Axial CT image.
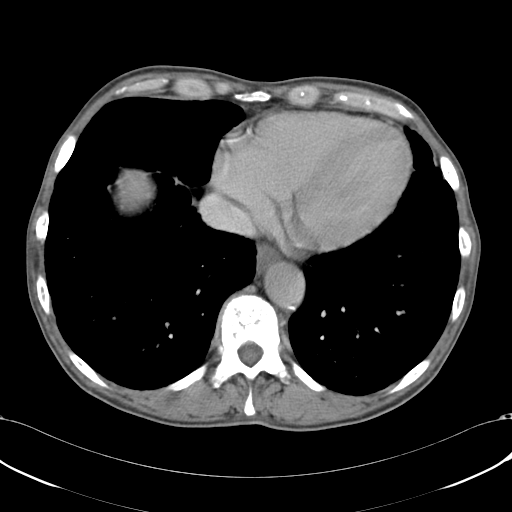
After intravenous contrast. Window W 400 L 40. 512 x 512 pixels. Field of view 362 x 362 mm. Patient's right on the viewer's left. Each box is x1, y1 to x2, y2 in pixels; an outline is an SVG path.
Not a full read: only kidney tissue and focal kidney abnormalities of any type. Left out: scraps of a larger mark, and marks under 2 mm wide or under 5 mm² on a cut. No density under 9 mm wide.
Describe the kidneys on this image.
The slice lies above the level of the kidneys, by roughly 5 cm; no kidney tissue is cut.